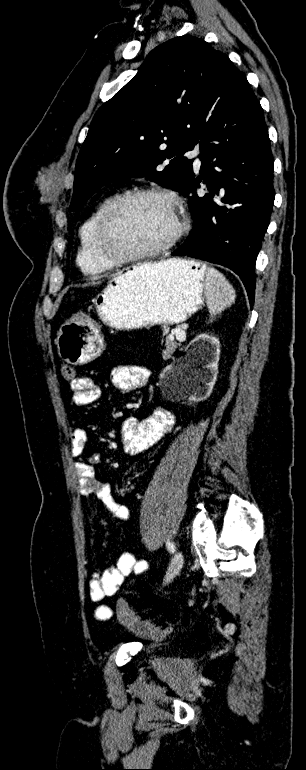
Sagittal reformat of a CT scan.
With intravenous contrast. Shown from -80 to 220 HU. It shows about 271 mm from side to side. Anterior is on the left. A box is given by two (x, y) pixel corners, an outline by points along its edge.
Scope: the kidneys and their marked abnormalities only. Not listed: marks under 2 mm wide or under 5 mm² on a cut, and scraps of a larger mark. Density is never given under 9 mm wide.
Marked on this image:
Left kidney (186, 333)-(223, 404).
The left kidney shows no marked focal lesion here.